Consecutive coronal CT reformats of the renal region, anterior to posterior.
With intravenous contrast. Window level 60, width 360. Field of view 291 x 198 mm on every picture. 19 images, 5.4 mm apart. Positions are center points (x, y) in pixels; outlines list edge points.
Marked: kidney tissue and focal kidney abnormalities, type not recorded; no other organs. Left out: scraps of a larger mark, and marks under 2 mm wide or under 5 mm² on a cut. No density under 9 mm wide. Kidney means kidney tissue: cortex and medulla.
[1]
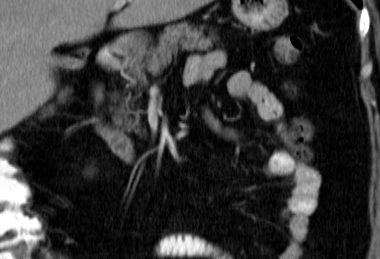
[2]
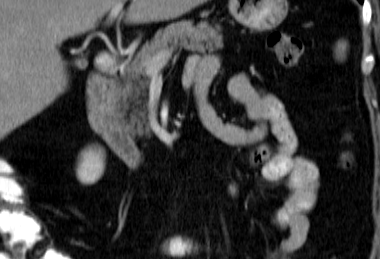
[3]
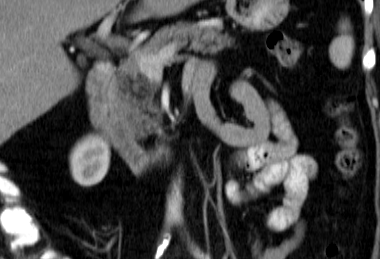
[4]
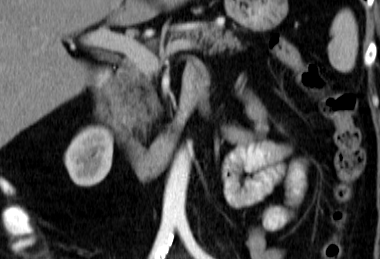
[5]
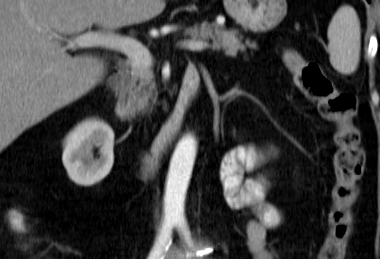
The right kidney comes into view on image 2. Images 1 to 5: no abnormality recorded.
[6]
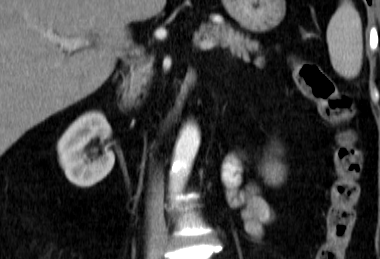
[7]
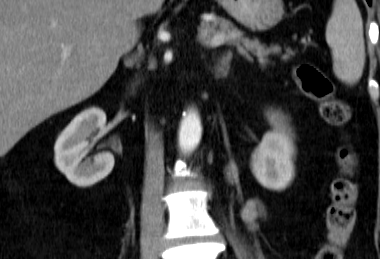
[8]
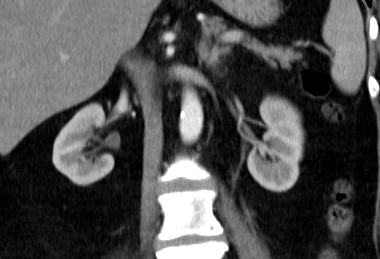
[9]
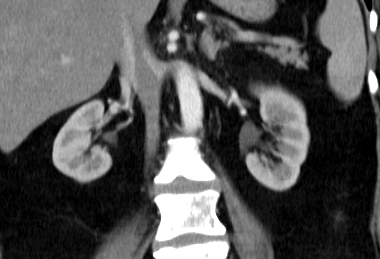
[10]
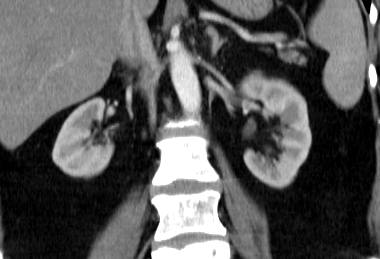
The left kidney comes into view on image 6. On image 6, right kidney center (86, 150) and left kidney center (274, 172). Images 6 to 10: no abnormality recorded.
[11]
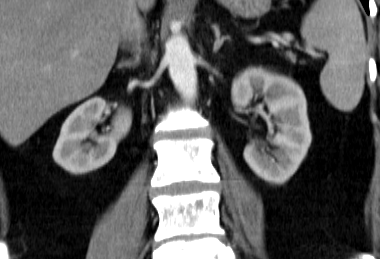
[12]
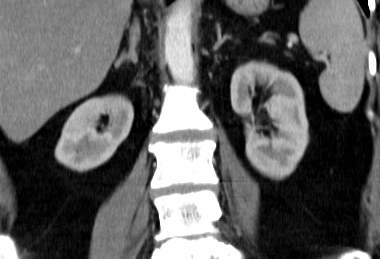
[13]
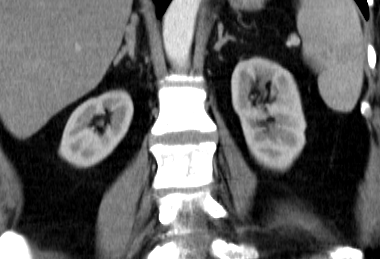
On image 13, right kidney center (97, 129) and left kidney center (268, 113). Images 11 to 13: no abnormality recorded.
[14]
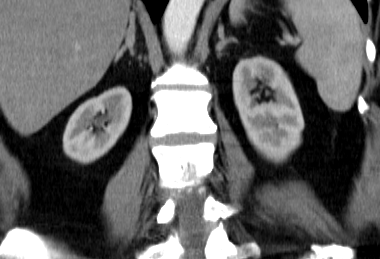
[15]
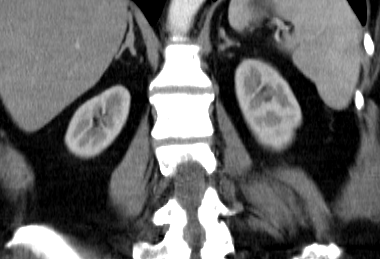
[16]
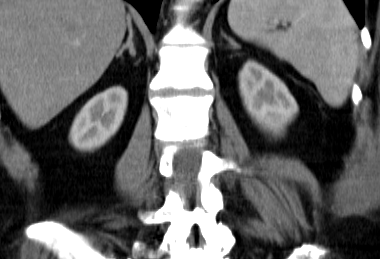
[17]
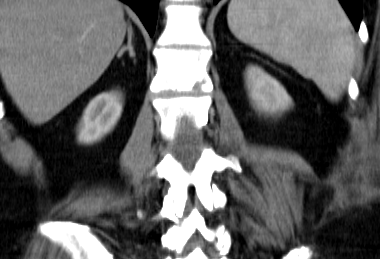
On image 16, right kidney center (99, 118) and left kidney center (268, 97). Images 14 to 17: no abnormality recorded.
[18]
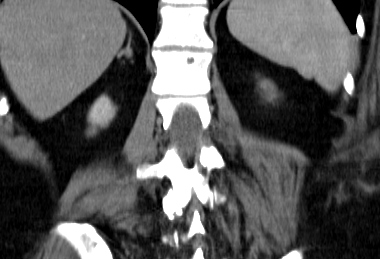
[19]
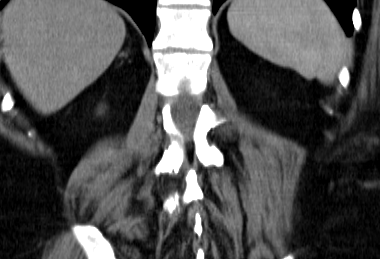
Image 18: right kidney center (103, 113) and left kidney center (267, 87). Images 18 to 19: no abnormality recorded. Left kidney: last seen on image 18. Right kidney: last seen on image 18.
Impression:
The right kidney has about 140 mL of tissue and no marked abnormalities.
Left kidney: about 11.5 cm long, about 140 mL of kidney tissue, no marked abnormalities.